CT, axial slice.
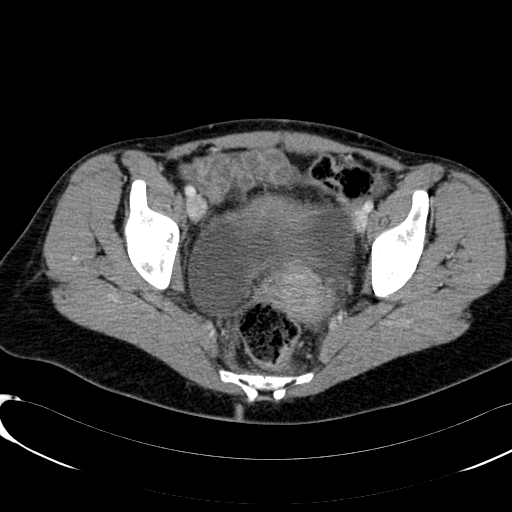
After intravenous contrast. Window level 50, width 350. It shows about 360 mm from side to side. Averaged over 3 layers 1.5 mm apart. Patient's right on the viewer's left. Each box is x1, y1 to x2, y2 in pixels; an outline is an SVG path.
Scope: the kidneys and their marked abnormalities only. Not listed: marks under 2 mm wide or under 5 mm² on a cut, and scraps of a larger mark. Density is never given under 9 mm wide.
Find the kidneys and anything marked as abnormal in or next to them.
This slice is about 13 cm below the level of the kidneys and shows no kidney.